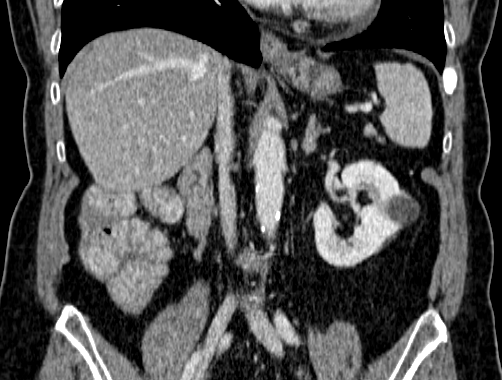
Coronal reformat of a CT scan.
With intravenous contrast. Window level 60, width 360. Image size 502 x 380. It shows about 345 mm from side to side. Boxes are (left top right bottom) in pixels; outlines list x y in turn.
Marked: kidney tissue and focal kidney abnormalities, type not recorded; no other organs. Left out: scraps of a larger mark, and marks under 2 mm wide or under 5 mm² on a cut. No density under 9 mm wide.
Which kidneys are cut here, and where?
The right kidney is not seen on this cut. Left kidney tissue: outline (357 161 375 161 384 166 403 190 403 194 396 194 390 199 384 208 384 210 390 219 398 223 400 225 400 229 387 242 383 244 379 248 378 252 374 255 370 255 351 268 339 268 337 266 334 266 322 257 317 249 314 231 314 216 317 208 320 205 326 205 330 210 334 222 336 224 336 229 334 232 334 236 336 238 342 238 344 241 346 238 353 236 355 234 362 217 363 208 372 202 368 198 368 193 366 190 363 190 357 196 348 196 345 192 346 187 342 179 344 168 345 166 353 164).
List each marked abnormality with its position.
- The left kidney has a lesion of 25 mm, lateral part, at (383 193 421 230); mean about 10 HU, darker than the nearby kidney tissue (about 175 HU).